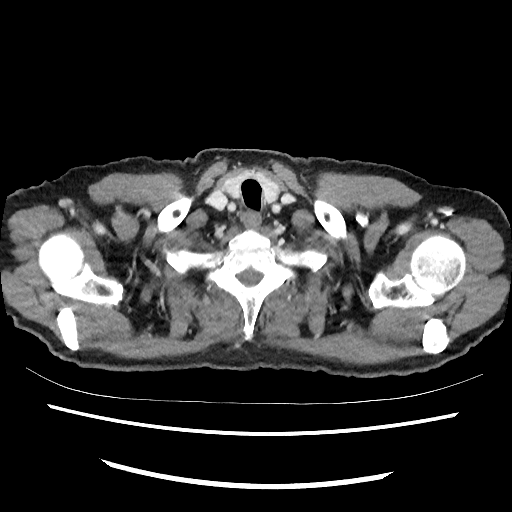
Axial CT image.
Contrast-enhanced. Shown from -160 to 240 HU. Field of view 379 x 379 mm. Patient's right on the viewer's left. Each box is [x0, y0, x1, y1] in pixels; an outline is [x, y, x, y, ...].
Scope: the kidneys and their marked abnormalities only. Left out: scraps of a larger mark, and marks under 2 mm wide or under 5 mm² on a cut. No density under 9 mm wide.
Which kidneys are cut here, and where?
The slice lies above the level of the kidneys, by about 29 cm; no kidney tissue is cut.
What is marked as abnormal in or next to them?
None.